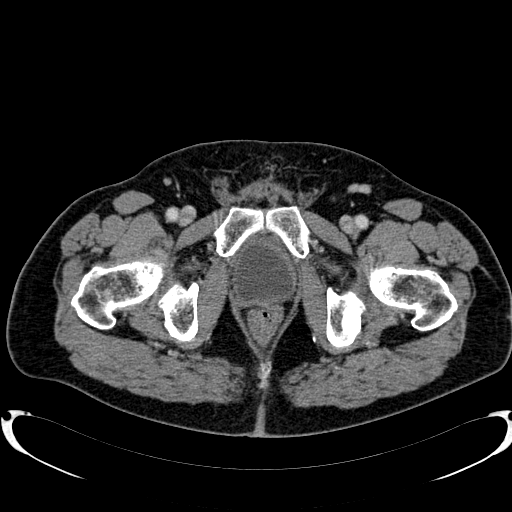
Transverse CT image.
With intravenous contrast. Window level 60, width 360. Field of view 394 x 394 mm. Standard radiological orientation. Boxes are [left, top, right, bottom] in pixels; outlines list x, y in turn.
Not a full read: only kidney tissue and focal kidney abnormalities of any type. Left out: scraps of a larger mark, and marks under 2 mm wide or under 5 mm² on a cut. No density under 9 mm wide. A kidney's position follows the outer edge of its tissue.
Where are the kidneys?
This slice is about 19 cm below the level of the kidneys and shows no kidney.
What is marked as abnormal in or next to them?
None.